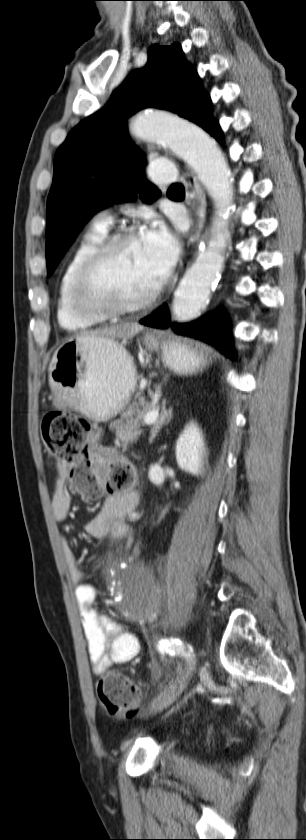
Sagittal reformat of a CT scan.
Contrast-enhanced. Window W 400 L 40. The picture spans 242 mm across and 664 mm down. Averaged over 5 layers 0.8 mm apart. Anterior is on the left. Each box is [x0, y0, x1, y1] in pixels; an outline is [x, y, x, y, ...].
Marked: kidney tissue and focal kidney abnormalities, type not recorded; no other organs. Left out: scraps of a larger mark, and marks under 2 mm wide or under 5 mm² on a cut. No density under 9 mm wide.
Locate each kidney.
Left kidney tissue: [174, 419, 207, 476].
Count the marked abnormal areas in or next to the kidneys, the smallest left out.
None.
The left kidney shows no marked focal lesion here.